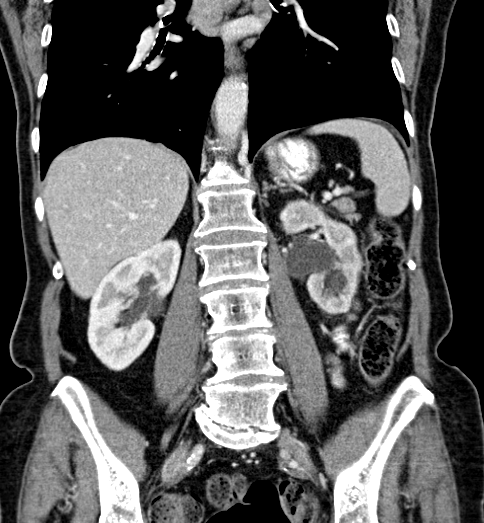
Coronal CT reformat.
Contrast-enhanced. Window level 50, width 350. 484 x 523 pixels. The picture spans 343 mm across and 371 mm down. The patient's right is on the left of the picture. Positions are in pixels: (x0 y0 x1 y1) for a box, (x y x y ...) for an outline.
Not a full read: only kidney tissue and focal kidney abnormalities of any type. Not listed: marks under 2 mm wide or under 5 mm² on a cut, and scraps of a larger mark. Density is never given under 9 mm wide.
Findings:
Right kidney tissue: outline (167 240 175 240 181 248 181 258 177 277 170 292 161 296 158 292 158 283 155 276 152 273 145 275 138 283 137 291 124 298 124 302 125 304 129 301 130 302 120 313 116 325 116 326 119 329 126 330 129 329 141 316 145 315 151 320 154 325 153 337 144 352 130 366 121 371 113 370 104 364 97 357 89 344 87 336 90 317 90 304 92 302 92 297 95 288 103 276 121 261 155 244). Left kidney tissue: outline (297 200 305 200 319 206 330 219 347 225 356 236 357 248 363 260 363 267 359 278 357 293 350 308 345 313 336 315 327 314 310 296 308 289 309 275 324 270 335 258 336 255 333 249 329 247 327 244 326 238 323 234 323 230 318 225 307 228 304 231 297 234 288 234 285 232 281 223 280 214 288 203).
No focal lesion is recorded in either kidney on this cut.